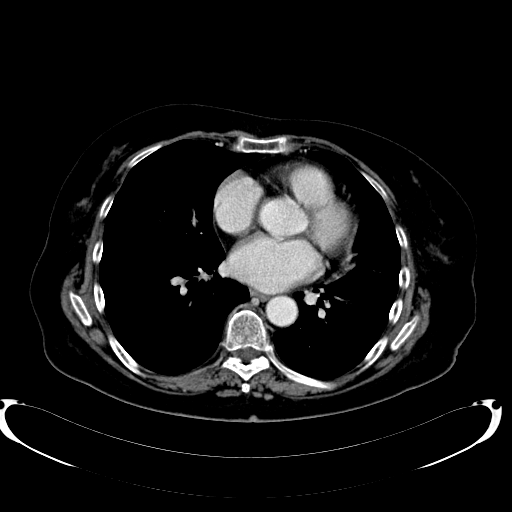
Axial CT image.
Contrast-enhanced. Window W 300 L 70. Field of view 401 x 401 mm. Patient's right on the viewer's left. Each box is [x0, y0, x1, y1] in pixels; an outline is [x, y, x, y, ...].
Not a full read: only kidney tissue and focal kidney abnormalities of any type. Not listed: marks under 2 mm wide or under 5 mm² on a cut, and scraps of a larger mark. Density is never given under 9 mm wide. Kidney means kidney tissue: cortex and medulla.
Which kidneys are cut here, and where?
The slice lies above the level of the kidneys, by about 10 cm; no kidney tissue is cut.
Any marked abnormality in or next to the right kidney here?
No.
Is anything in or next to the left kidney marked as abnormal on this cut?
No.